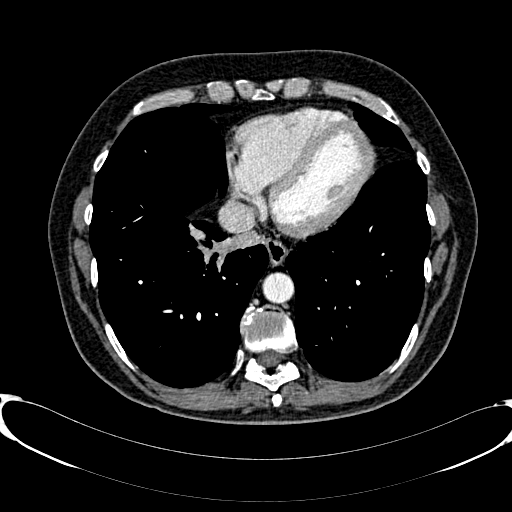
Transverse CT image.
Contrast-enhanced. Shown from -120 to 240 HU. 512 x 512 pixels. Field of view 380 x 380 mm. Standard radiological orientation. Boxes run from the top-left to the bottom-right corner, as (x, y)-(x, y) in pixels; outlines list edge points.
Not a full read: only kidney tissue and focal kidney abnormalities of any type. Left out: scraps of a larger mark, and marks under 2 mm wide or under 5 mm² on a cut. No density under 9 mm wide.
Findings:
The slice lies above the level of the kidneys, by roughly 9 cm; no kidney tissue is cut.